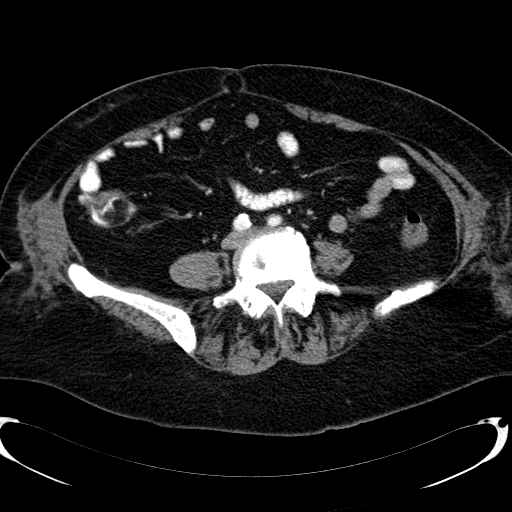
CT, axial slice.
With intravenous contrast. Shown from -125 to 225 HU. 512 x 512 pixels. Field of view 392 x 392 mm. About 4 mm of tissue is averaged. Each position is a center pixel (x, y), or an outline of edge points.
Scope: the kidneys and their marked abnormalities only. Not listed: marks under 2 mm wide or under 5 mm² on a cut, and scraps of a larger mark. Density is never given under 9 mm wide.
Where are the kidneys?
The slice lies below the level of the kidneys, by about 4 cm; no kidney tissue is cut.
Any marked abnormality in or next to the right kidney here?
No.
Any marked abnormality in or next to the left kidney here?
No.